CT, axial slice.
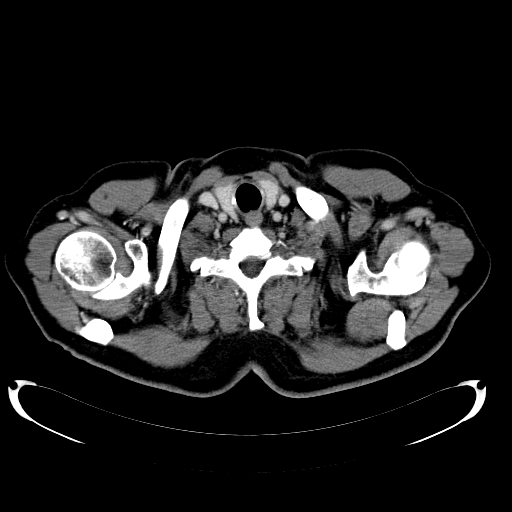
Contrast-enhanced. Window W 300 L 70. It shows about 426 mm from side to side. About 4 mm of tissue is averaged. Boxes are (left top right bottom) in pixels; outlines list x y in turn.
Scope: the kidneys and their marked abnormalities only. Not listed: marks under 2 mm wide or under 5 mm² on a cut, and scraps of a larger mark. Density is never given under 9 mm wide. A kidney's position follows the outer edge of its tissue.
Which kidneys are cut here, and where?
This slice is roughly 28 cm above the level of the kidneys and shows no kidney.
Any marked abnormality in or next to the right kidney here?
No.
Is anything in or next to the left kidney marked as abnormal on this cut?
No.